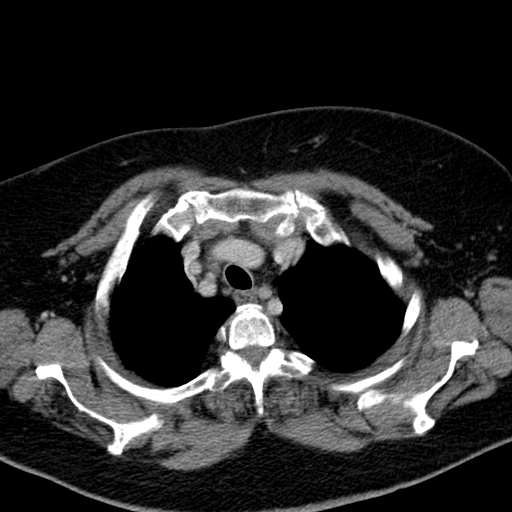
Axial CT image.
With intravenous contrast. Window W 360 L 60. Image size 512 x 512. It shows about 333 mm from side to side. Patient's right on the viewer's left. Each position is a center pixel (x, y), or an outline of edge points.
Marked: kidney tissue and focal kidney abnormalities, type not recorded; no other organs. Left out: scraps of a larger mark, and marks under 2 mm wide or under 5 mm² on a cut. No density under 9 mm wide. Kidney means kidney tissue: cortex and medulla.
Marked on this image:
This slice is roughly 21 cm above the level of the kidneys and shows no kidney.